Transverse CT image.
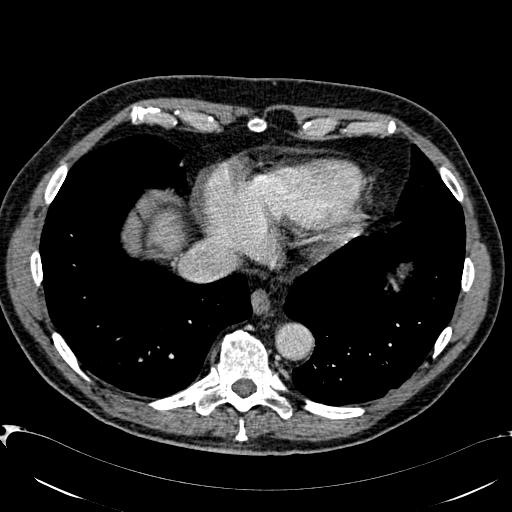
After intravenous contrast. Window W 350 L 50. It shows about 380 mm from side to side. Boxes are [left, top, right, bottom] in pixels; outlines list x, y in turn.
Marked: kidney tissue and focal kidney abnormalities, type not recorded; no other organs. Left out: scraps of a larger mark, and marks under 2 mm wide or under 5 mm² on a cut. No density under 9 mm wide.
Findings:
The slice lies above the level of the kidney, by roughly 7 cm; no kidney tissue is cut.